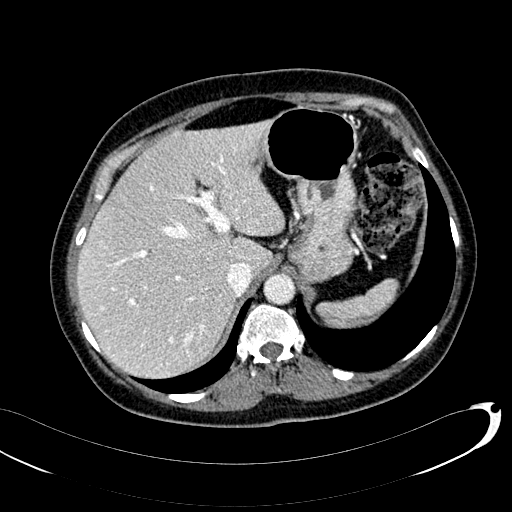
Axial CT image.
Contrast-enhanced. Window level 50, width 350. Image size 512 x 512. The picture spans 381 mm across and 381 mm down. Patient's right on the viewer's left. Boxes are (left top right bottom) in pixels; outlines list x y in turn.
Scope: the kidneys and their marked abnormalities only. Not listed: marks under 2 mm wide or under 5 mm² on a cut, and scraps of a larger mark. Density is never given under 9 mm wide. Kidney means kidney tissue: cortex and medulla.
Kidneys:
The slice lies above the level of the kidneys, by roughly 3 cm; no kidney tissue is cut.